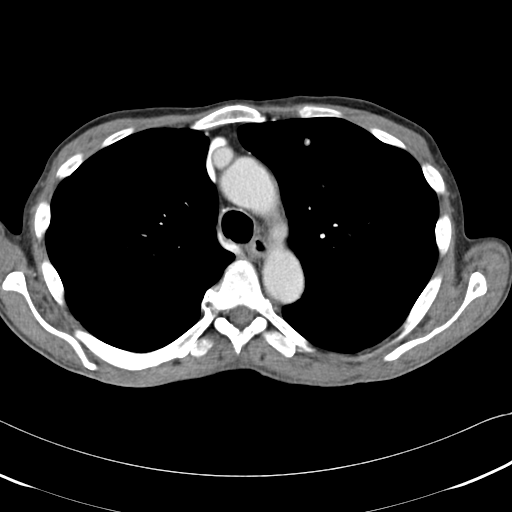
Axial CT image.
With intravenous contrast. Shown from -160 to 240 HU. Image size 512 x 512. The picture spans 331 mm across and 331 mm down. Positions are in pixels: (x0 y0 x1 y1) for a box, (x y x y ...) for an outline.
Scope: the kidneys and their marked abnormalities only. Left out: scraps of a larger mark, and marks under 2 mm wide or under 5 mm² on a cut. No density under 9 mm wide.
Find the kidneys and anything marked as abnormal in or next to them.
The slice lies above the level of the kidneys, by about 16 cm; no kidney tissue is cut.